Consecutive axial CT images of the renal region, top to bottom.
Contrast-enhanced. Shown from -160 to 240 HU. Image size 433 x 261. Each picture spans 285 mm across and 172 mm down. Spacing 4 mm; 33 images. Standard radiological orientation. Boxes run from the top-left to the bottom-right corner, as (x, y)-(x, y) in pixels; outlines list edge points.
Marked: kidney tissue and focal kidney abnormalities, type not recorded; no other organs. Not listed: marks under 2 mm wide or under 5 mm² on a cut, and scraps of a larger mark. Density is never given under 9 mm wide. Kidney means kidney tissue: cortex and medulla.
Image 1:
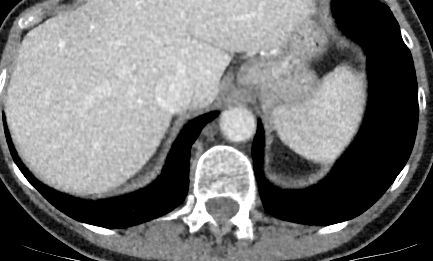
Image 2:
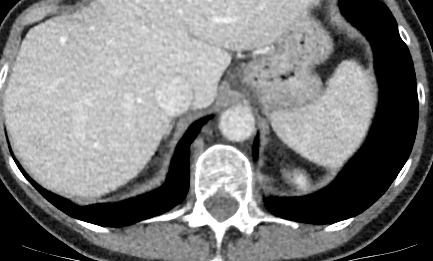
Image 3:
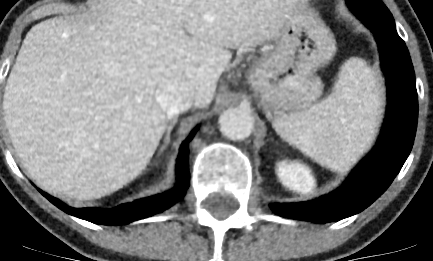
The left kidney comes into view on image 2. On image 2, left kidney (282, 167)-(311, 191). No abnormality is marked on images 1 to 3.
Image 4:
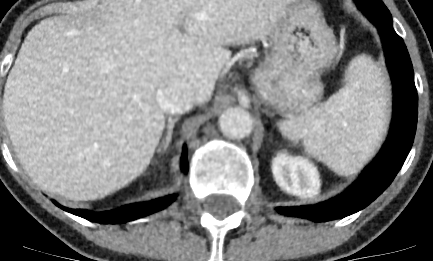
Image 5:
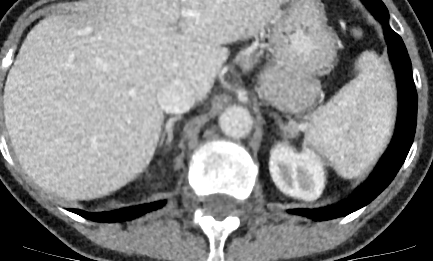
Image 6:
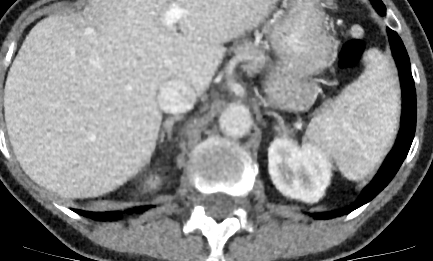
The right kidney comes into view on image 6. On image 6, right kidney (143, 173)-(163, 191) and left kidney (266, 135)-(334, 206). No abnormality is marked on images 4 to 6.
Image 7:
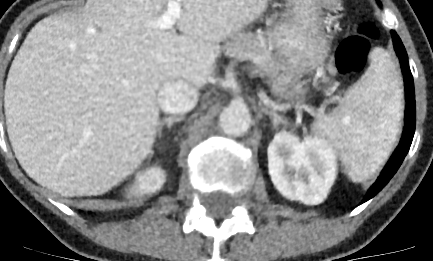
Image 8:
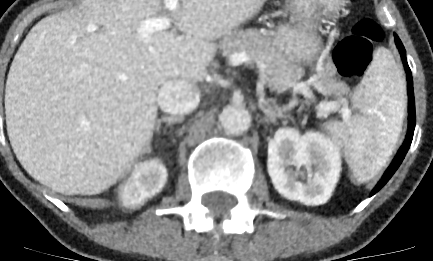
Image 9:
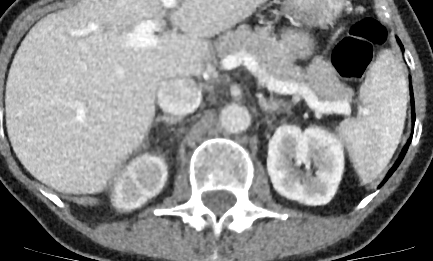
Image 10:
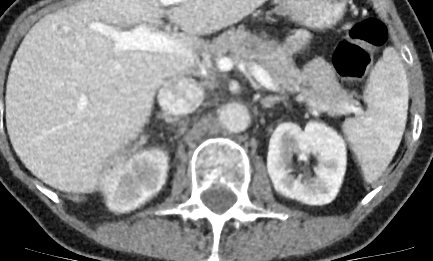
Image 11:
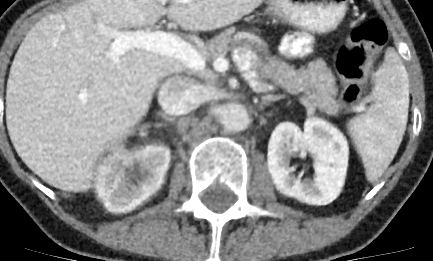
On image 8, right kidney (116, 157)-(170, 212) and left kidney (266, 126)-(343, 208). Images 7 to 11: no abnormality recorded.
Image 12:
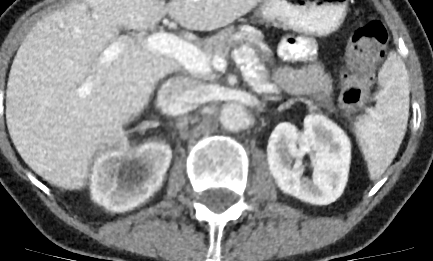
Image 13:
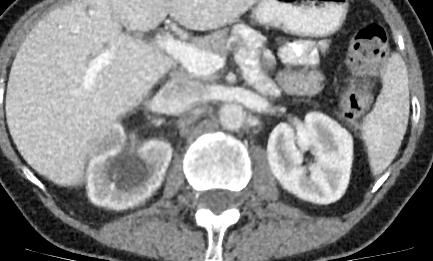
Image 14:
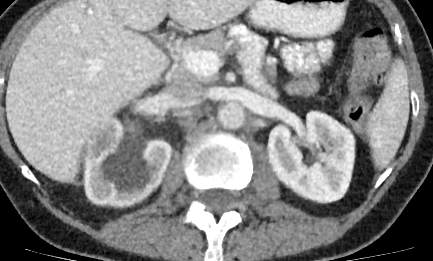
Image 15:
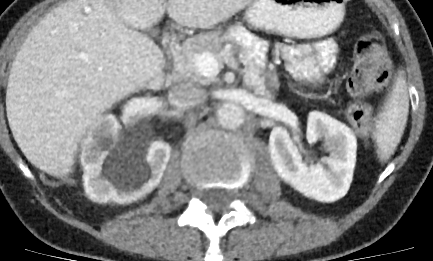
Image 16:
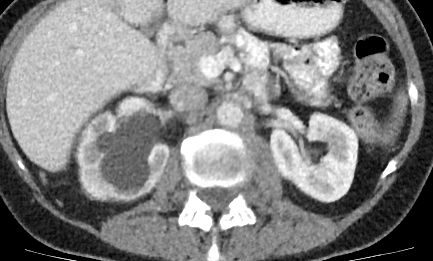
Image 14: right kidney (81, 117)-(173, 209) and left kidney (266, 110)-(357, 205). Images 12 to 16: no abnormality recorded.
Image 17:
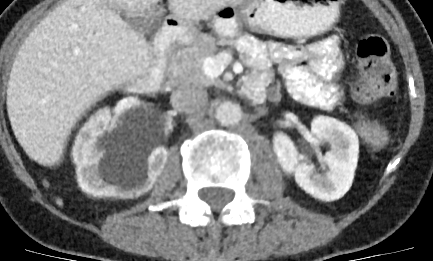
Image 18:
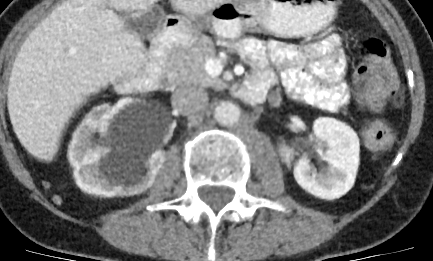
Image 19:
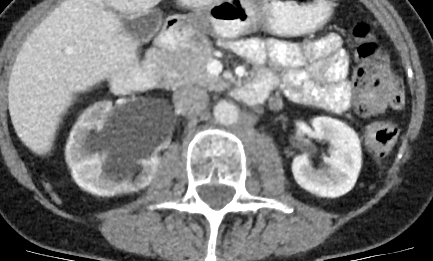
On image 19, right kidney (64, 99)-(161, 199) and left kidney (291, 114)-(365, 200). Images 17 to 19: no abnormality recorded.
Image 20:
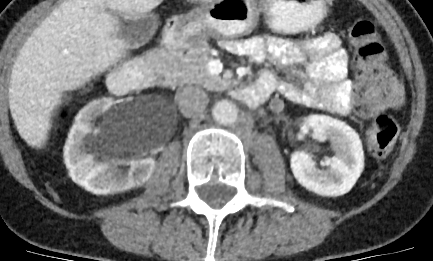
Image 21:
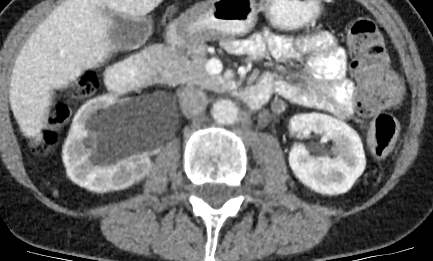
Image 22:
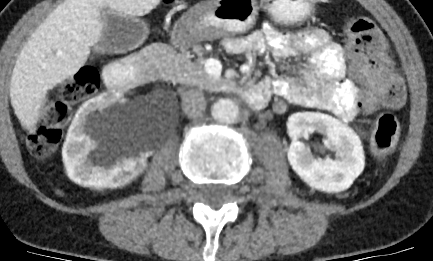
Image 22: right kidney (60, 90)-(149, 193) and left kidney (285, 110)-(368, 196). Images 20 to 22: no abnormality recorded.
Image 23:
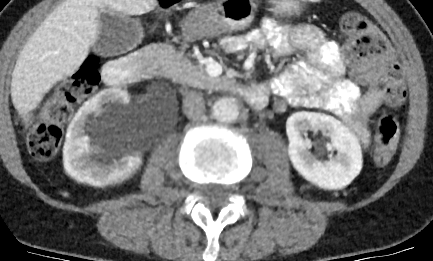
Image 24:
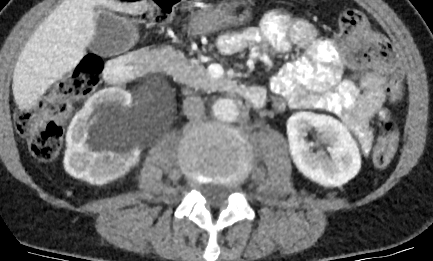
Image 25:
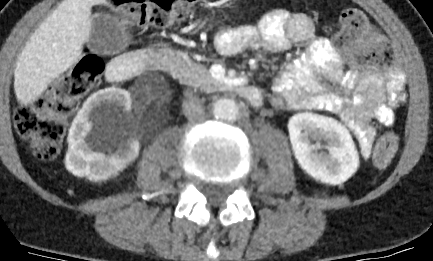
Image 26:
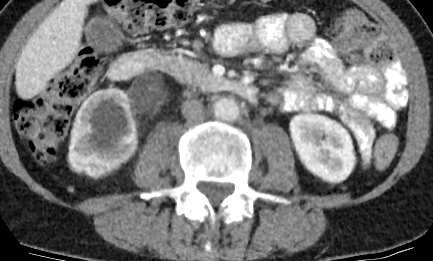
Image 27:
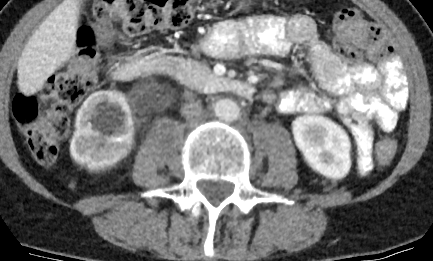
On image 23, right kidney (61, 87)-(143, 188) and left kidney (284, 110)-(365, 193). Images 23 to 27: no abnormality recorded.
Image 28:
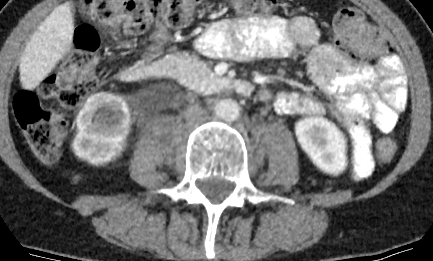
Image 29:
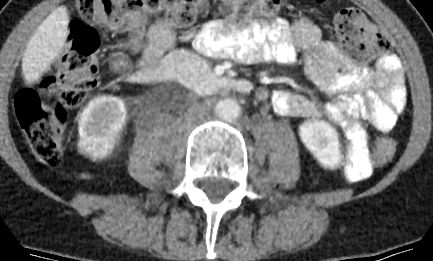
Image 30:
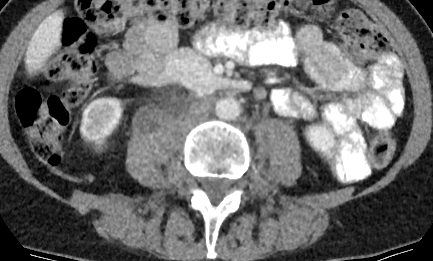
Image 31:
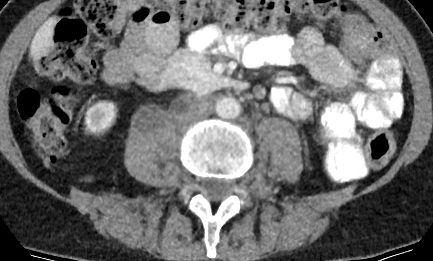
On image 28, right kidney (72, 91)-(134, 168) and left kidney (294, 116)-(348, 177). No abnormality is marked on images 28 to 31. The left kidney ends on image 30.
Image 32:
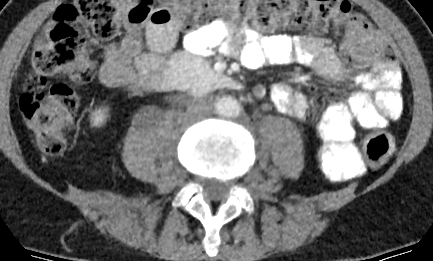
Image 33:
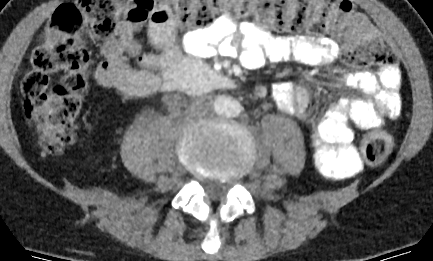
On image 32, right kidney (90, 107)-(111, 127). Images 32 to 33: no abnormality recorded. Right kidney: last seen on image 32.
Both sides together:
Right kidney: about 12.5 cm long, about 130 mL of kidney tissue, no marked abnormalities.
The left kidney measures about 12 cm from pole to pole (tissue volume about 180 mL), with no marked abnormalities.